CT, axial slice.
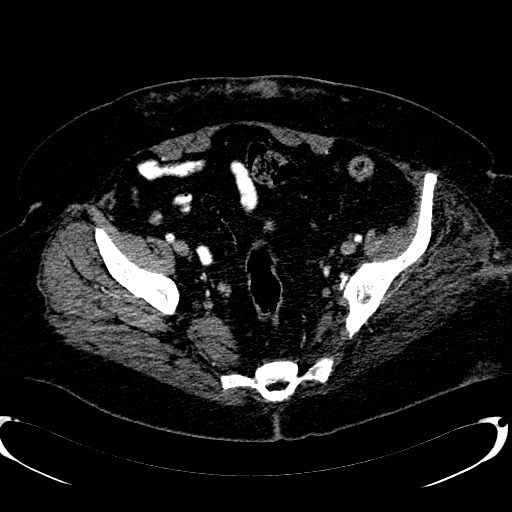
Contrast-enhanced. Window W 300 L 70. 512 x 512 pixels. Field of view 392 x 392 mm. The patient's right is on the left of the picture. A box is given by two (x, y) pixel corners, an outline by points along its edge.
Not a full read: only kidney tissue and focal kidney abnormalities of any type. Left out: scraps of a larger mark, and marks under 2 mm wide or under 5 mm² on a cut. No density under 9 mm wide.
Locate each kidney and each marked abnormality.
This slice is about 13 cm below the level of the kidneys and shows no kidney.